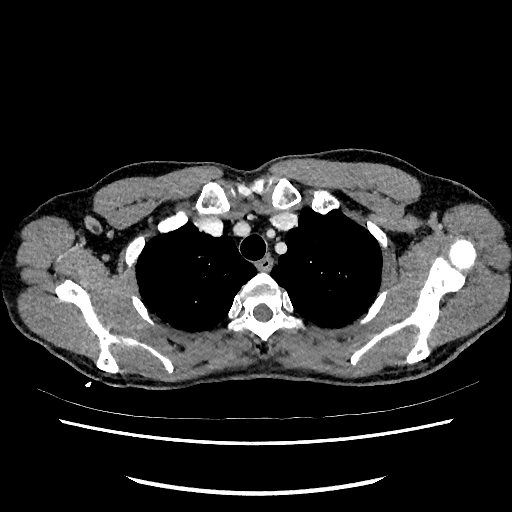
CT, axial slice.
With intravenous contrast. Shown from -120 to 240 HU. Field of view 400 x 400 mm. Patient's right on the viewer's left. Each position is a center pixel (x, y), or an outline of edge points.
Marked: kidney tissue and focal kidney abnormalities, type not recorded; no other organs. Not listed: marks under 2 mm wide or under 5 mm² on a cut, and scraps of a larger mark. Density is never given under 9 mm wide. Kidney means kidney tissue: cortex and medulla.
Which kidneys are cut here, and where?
The slice lies above the level of the kidneys, by about 25 cm; no kidney tissue is cut.
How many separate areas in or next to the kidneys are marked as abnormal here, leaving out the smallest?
None.